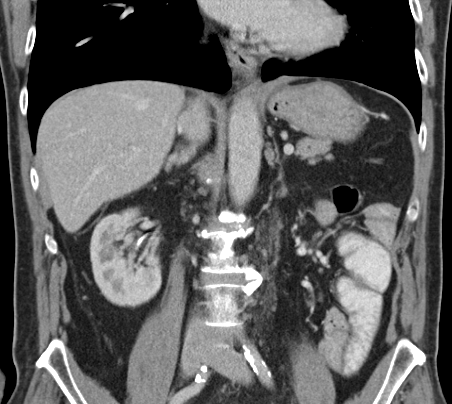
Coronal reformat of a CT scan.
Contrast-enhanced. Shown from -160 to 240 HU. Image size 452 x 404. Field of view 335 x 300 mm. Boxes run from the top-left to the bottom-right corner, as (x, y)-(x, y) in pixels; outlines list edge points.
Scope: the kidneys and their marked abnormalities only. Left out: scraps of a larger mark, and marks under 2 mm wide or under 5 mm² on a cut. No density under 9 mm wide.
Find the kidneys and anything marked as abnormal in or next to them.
Right kidney (88, 207)-(163, 308). The left renal fossa holds no kidney.